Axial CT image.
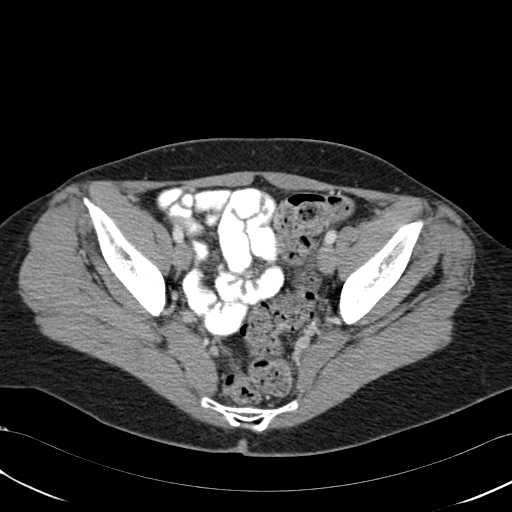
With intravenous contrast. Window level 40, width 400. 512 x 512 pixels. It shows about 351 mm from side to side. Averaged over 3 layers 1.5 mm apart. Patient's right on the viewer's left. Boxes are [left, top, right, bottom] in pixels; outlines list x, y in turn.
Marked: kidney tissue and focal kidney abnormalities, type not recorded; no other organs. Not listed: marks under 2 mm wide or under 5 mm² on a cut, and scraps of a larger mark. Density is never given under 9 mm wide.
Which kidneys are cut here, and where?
The slice lies below the level of the kidneys, by about 13 cm; no kidney tissue is cut.
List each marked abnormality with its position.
None.